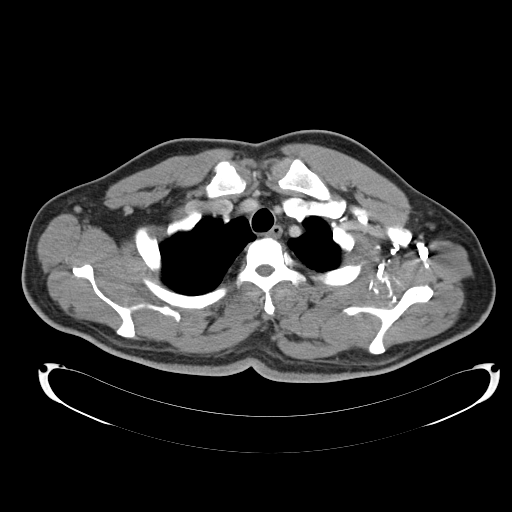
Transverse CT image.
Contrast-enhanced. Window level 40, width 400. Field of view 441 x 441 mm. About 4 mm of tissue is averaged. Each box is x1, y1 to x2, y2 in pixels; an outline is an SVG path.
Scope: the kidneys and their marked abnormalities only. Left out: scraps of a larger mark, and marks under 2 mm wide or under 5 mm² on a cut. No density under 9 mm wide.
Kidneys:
This slice is about 22 cm above the level of the kidneys and shows no kidney.